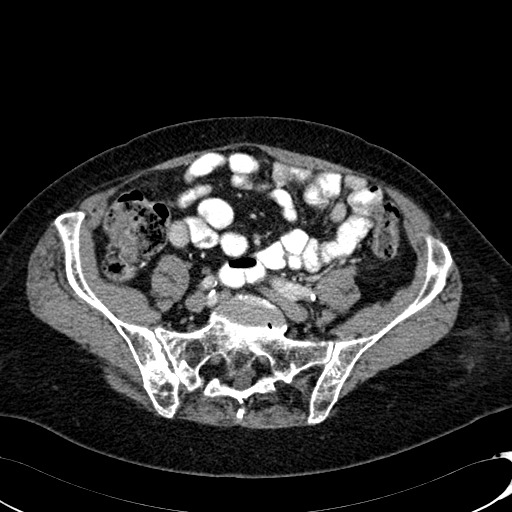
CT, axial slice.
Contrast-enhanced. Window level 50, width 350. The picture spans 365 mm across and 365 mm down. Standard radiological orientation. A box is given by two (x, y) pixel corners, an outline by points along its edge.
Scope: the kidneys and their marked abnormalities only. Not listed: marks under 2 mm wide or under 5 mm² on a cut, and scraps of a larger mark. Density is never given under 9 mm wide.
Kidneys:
The slice lies below the level of the kidneys, by roughly 5 cm; no kidney tissue is cut.